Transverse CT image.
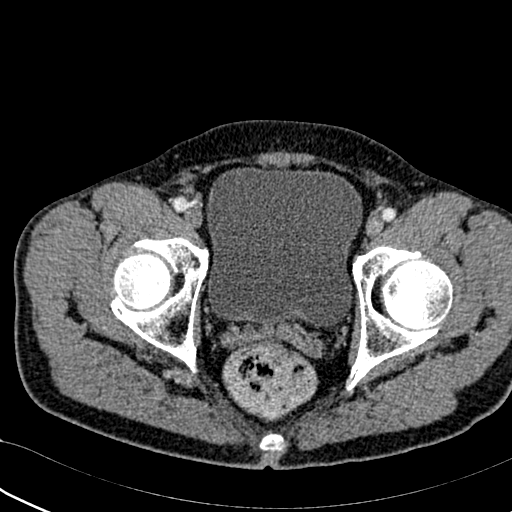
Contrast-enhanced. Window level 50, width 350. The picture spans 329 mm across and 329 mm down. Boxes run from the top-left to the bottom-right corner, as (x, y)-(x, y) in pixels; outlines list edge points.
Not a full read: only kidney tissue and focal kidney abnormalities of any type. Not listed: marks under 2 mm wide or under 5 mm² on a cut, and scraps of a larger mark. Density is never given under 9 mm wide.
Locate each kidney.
This slice is roughly 17 cm below the level of the kidney and shows no kidney.
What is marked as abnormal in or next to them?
None.